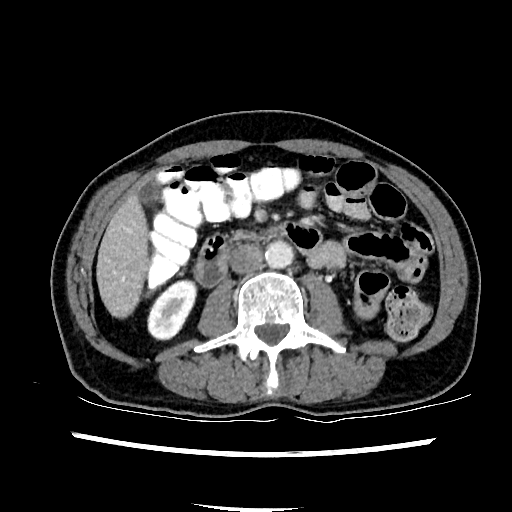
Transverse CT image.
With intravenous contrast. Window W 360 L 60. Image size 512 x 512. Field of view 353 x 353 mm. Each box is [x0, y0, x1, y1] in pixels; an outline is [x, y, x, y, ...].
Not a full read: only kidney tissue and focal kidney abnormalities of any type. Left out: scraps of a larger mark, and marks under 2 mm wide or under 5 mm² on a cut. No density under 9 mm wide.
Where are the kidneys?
Right kidney tissue: outline [183, 280, 193, 281, 194, 285, 196, 286, 196, 297, 194, 298, 193, 306, 191, 307, 190, 312, 187, 314, 183, 325, 178, 330, 176, 335, 172, 336, 171, 338, 155, 338, 149, 332, 148, 326, 149, 313, 151, 312, 152, 306, 162, 293, 166, 292, 173, 284], cut through its lower pole. No left kidney on this image.
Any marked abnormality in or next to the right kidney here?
No. The right kidney shows no marked focal abnormality here.
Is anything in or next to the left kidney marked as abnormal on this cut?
No.